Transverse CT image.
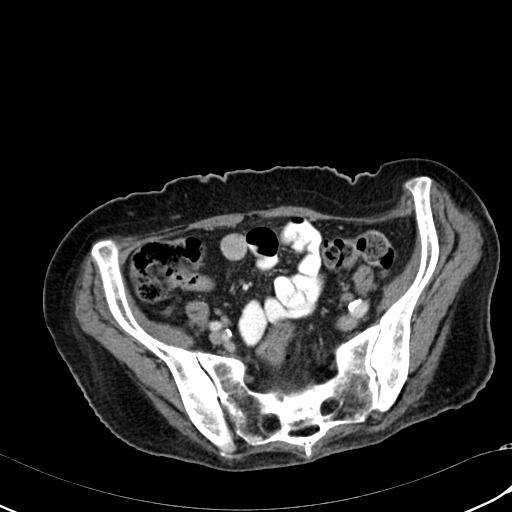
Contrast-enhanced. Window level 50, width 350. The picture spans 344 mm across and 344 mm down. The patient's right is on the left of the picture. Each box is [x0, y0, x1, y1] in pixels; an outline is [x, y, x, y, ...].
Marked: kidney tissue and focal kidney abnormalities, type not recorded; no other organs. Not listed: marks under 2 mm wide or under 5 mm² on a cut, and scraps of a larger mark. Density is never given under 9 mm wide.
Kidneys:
No kidney is on this slice, which lies about 8 cm below the level of the kidneys.